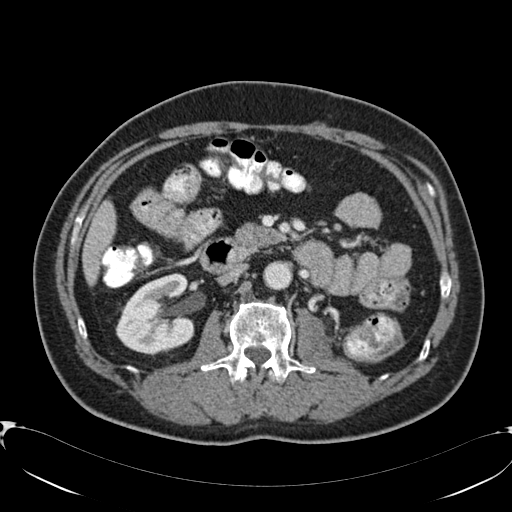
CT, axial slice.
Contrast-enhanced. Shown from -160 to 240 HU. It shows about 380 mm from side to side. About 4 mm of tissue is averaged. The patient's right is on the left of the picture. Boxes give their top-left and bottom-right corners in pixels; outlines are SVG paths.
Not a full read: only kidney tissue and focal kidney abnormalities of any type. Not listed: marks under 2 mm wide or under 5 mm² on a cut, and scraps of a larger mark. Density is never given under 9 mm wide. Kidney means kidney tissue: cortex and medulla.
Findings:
The right renal parenchyma is at x1=114 y1=272 x2=195 y2=354, at the level of its middle third. The left renal fossa holds no kidney.
No focal abnormality is marked in the right kidney on this image.